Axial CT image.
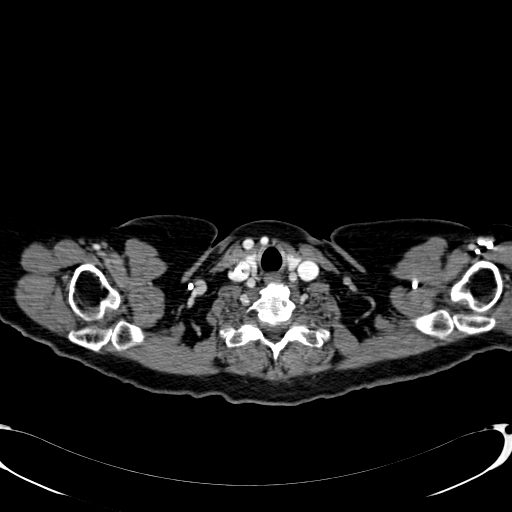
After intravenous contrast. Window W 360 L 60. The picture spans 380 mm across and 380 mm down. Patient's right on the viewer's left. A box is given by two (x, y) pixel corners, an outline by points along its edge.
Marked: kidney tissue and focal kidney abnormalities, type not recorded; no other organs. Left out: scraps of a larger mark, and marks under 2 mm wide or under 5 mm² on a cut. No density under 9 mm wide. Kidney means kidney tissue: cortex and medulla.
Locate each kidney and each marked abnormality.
No kidney is on this slice, which lies about 27 cm above the level of the kidneys.